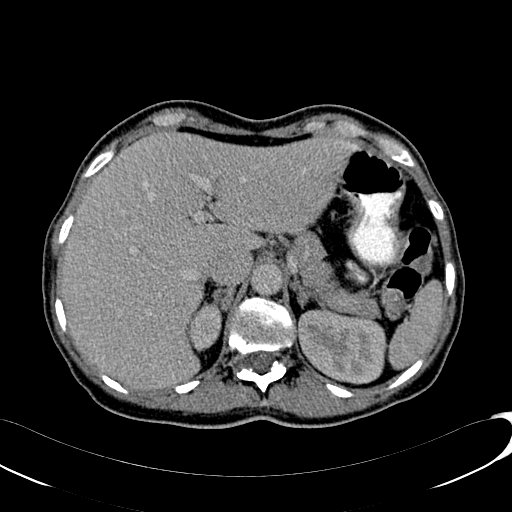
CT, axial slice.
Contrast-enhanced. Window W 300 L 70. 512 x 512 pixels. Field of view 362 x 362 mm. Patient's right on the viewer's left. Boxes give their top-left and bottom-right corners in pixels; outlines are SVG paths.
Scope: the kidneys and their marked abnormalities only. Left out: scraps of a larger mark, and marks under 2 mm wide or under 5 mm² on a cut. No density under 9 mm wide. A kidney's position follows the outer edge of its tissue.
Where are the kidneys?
Right kidney tissue: outline M211 307L215 309L220 315L221 323L219 332L213 343L206 347H197L195 345L192 337L193 324L197 316L203 310Z; the slice crosses its upper third. Left kidney tissue: outline M307 311H325L326 313L342 315L343 317L375 321L382 328L386 339L385 354L383 355V369L378 378L367 384H354L350 382H342L336 379H332L329 376L325 375L324 373L318 371L304 354L298 338V320L300 319L301 315L306 313Z, cut through its upper third.
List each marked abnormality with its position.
No abnormality is recorded in either kidney on this cut.